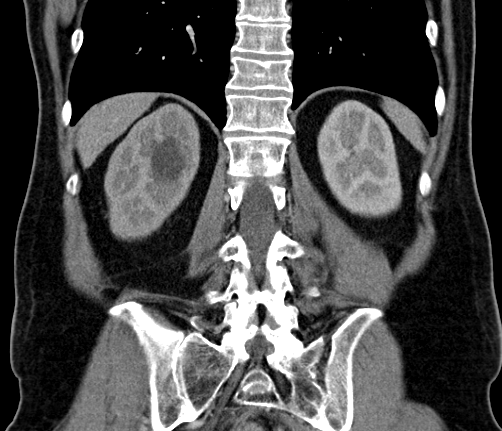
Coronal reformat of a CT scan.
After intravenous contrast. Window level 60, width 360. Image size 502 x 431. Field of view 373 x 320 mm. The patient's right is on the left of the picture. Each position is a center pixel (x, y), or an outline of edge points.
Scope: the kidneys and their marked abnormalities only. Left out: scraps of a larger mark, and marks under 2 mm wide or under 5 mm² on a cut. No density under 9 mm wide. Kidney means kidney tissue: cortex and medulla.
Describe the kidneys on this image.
Right kidney tissue: outline (167, 104) (180, 104) (183, 106) (190, 112) (194, 124) (197, 127) (197, 132) (200, 139) (200, 159) (195, 174) (186, 194) (175, 210) (149, 235) (142, 237) (119, 235) (114, 231) (110, 223) (109, 210) (106, 205) (105, 179) (108, 164) (122, 141) (129, 134) (133, 127) (147, 115). Left kidney tissue: outline (347, 100) (355, 100) (363, 103) (381, 116) (389, 127) (392, 134) (394, 146) (396, 148) (397, 162) (400, 172) (402, 196) (399, 206) (390, 213) (384, 215) (367, 215) (352, 212) (344, 206) (334, 195) (325, 179) (318, 152) (319, 134) (324, 123) (335, 106).
No lesion is recorded in either kidney on this cut.